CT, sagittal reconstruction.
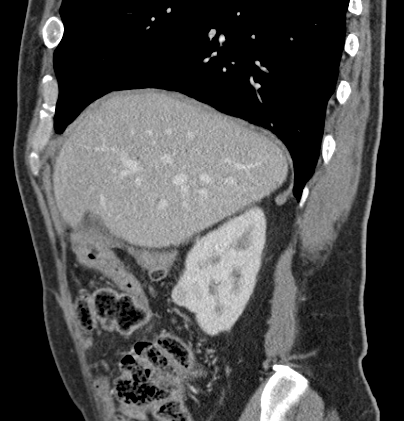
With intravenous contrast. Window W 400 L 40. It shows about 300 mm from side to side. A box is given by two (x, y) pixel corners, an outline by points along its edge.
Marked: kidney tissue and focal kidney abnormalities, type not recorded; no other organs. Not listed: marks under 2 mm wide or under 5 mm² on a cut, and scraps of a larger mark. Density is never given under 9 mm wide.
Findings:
Right kidney tissue: (171, 204)-(268, 336).
- The right kidney has a focal lesion of 8 by 8 mm, anterior lower pole, at (174, 291)-(187, 303).